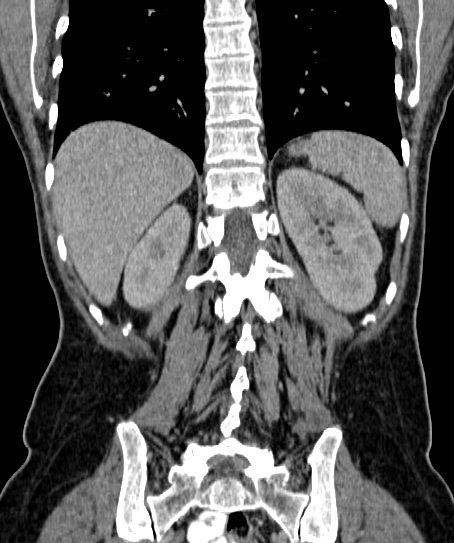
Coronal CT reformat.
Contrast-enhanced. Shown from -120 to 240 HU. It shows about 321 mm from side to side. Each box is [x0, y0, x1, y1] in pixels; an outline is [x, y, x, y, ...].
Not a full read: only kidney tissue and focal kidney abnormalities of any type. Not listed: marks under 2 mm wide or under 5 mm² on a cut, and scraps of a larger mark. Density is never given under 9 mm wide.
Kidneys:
Right kidney tissue: outline [172, 208, 181, 208, 187, 212, 189, 219, 185, 252, 181, 262, 179, 276, 173, 288, 161, 299, 158, 299, 153, 308, 134, 308, 127, 301, 124, 291, 126, 263, 131, 251, 136, 244, 150, 230, 151, 227]. Left kidney tissue: outline [289, 168, 303, 168, 309, 172, 319, 174, 335, 182, 348, 191, 361, 204, 363, 210, 372, 223, 372, 226, 381, 244, 383, 259, 378, 266, 374, 277, 377, 285, 376, 292, 373, 294, 371, 301, 367, 303, 363, 308, 360, 308, 357, 312, 345, 312, 333, 303, 330, 303, 323, 299, 323, 294, 318, 291, 311, 277, 308, 274, 295, 243, 284, 227, 282, 216, 280, 214, 279, 202, 277, 200, 277, 187, 280, 174, 284, 170, 287, 170].
No lesion is recorded in either kidney on this cut.